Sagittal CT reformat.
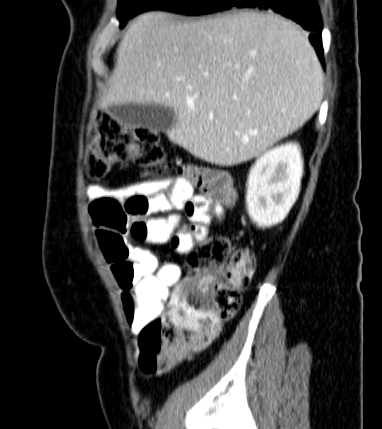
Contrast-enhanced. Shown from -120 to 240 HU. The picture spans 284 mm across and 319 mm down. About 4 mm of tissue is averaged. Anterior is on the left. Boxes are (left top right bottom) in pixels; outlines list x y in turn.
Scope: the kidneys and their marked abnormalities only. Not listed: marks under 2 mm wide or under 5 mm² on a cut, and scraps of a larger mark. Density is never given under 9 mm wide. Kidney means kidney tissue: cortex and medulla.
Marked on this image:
Right kidney (244 141 305 230).
No focal abnormality is marked in the right kidney on this image.